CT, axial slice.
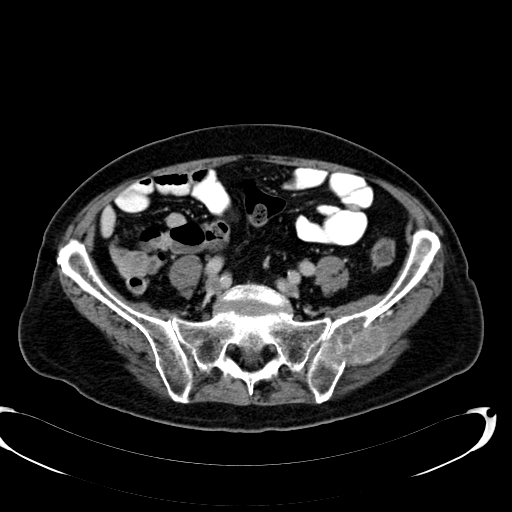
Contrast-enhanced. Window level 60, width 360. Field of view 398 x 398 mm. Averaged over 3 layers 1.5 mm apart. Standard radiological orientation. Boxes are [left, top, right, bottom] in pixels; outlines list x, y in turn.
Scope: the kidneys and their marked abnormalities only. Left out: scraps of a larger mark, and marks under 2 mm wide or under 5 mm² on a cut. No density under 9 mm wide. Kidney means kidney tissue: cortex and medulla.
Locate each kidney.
The slice lies below the level of the kidneys, by about 8 cm; no kidney tissue is cut.
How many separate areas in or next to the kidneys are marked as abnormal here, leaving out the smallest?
None.